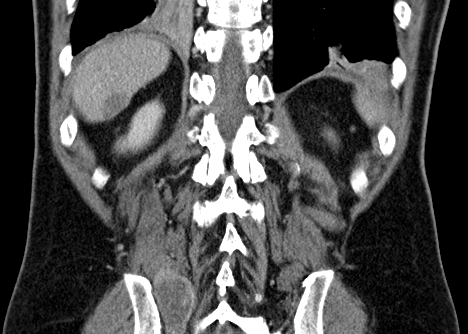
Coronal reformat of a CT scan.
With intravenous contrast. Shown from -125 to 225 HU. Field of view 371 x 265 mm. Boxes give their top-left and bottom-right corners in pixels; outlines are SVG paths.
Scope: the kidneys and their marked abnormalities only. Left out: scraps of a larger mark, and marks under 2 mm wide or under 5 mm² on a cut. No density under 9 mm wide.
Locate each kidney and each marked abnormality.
Right kidney tissue: outline M153 101H159L163 109L157 133L141 149L119 151L118 140L124 138L127 135L126 132L139 110Z. The left renal parenchyma is at x1=324 y1=130 x2=337 y2=143.
No focal abnormality is marked in either kidney on this image.